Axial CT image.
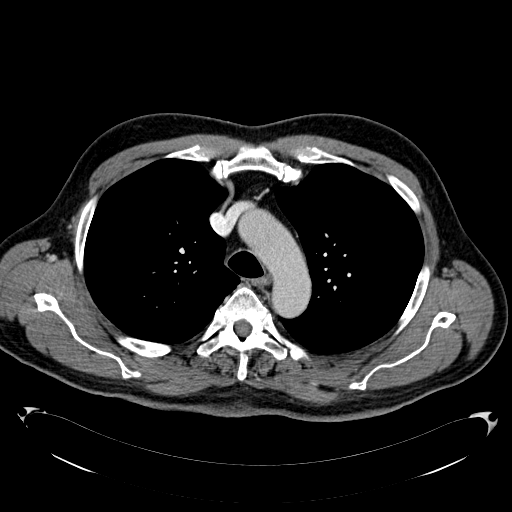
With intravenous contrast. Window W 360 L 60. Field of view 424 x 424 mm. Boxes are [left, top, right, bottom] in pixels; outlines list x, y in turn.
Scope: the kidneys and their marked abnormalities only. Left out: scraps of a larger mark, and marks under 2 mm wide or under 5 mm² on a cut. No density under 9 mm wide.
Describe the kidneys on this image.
This slice is roughly 20 cm above the level of the kidney and shows no kidney.